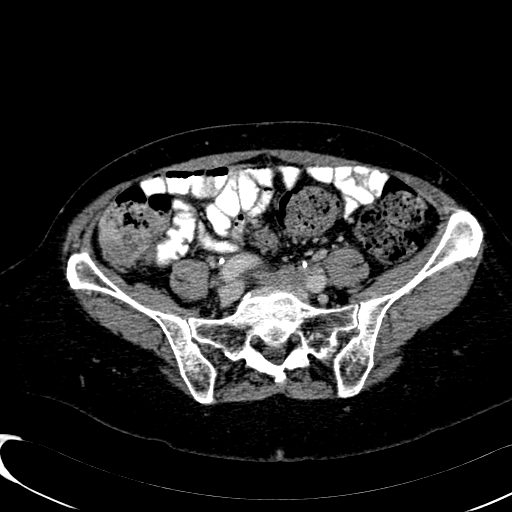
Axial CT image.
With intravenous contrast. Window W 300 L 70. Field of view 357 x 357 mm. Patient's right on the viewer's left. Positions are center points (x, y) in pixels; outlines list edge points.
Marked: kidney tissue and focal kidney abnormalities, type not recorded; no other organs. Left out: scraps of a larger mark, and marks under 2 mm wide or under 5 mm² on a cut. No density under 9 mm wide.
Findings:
No kidney is on this slice, which lies about 7 cm below the level of the kidneys.